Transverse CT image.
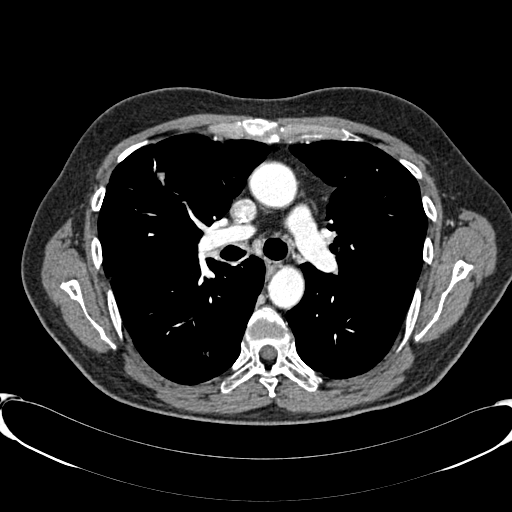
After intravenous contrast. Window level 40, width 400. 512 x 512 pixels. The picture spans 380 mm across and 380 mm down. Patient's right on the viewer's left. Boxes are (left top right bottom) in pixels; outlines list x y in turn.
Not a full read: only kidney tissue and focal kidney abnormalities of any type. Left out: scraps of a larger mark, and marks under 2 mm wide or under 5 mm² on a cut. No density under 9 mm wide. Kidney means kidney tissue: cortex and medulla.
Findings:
No kidney is on this slice, which lies roughly 20 cm above the level of the kidneys.